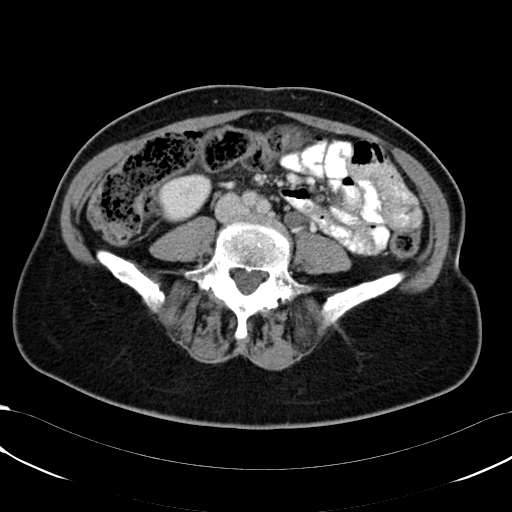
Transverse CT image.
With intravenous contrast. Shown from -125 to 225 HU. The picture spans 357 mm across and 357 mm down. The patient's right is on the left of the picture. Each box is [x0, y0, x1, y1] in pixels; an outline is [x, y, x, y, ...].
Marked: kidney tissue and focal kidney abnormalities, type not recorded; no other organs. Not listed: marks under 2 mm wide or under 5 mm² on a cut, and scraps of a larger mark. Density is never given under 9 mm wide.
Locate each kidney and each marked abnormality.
Right kidney [157, 173, 211, 221]; the slice crosses its lower third. The left kidney is not seen on this cut.
The right kidney shows no marked focal abnormality here.